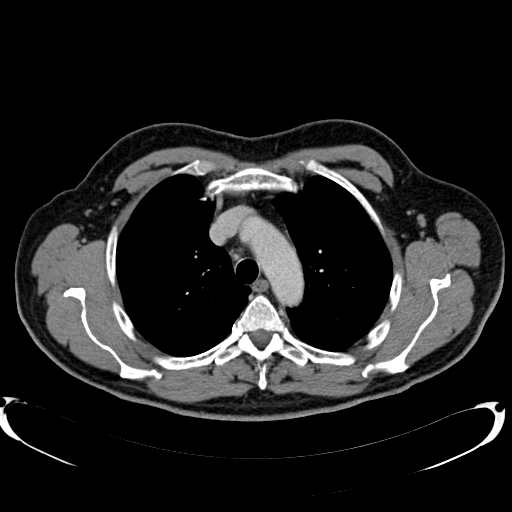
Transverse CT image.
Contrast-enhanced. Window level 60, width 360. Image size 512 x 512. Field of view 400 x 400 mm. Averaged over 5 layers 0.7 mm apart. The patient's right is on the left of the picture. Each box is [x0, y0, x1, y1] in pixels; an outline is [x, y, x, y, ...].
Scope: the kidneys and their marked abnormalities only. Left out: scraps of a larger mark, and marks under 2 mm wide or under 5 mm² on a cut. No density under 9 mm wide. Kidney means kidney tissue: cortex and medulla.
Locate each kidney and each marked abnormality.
The slice lies above the level of the kidneys, by roughly 18 cm; no kidney tissue is cut.